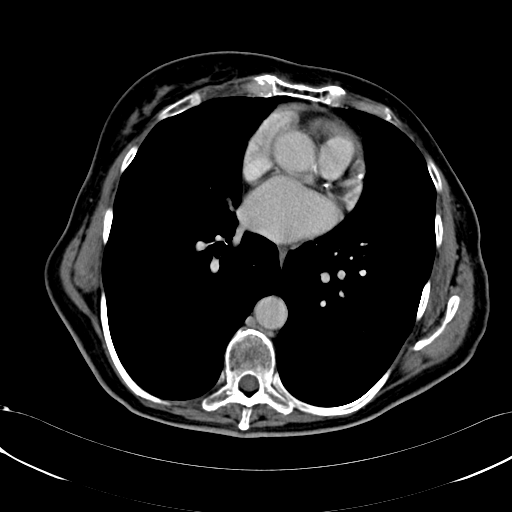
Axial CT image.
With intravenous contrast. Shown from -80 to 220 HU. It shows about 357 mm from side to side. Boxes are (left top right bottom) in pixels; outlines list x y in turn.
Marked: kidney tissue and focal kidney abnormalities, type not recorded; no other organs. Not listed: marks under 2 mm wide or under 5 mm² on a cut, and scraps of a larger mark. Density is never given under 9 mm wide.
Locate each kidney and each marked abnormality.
No kidney is on this slice, which lies roughly 14 cm above the level of the kidneys.